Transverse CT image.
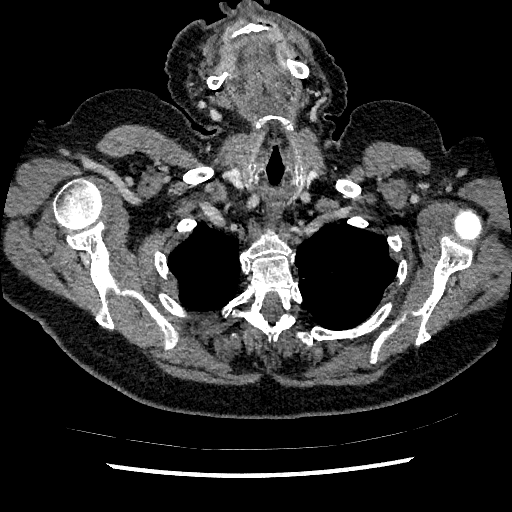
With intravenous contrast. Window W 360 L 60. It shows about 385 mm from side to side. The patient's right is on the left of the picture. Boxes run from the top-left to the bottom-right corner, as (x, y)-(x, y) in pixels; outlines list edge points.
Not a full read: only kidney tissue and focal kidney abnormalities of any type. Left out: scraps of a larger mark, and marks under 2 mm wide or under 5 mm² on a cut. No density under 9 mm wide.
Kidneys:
This slice is about 19 cm above the level of the kidneys and shows no kidney.